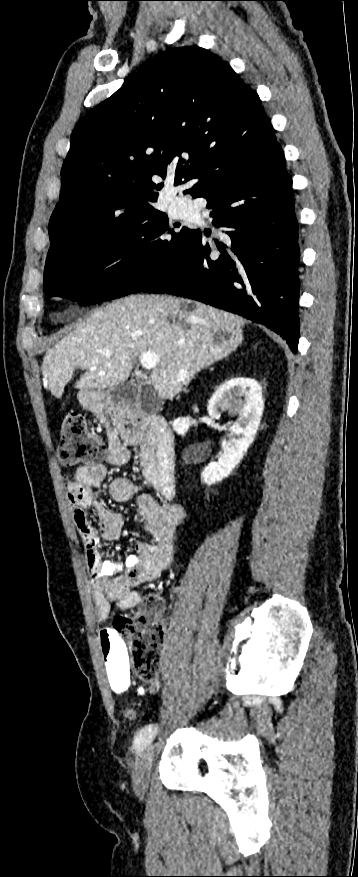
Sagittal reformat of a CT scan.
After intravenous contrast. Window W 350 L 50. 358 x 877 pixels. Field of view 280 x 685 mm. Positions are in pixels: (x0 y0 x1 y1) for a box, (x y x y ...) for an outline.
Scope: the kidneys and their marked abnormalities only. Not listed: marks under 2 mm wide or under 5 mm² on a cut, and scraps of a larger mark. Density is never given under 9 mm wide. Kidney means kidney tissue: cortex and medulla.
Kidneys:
Right kidney tissue: outline (236 375 244 375 247 378 253 378 258 381 261 385 263 394 263 414 260 419 260 425 254 440 246 452 245 456 242 458 239 465 229 476 210 486 204 482 201 477 201 473 209 462 217 461 220 458 223 451 226 448 226 443 230 439 230 427 235 423 239 417 225 412 218 419 213 419 208 414 208 403 213 394 216 392 216 390 227 380 234 378).
No focal abnormality is recorded in the right kidney on this cut.